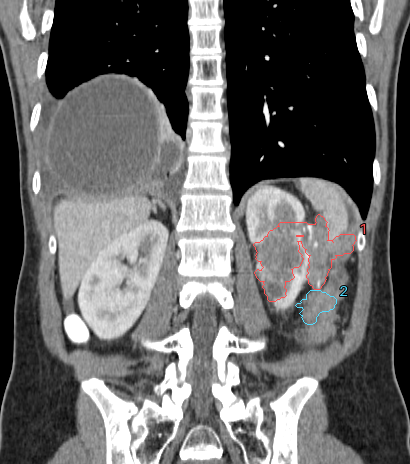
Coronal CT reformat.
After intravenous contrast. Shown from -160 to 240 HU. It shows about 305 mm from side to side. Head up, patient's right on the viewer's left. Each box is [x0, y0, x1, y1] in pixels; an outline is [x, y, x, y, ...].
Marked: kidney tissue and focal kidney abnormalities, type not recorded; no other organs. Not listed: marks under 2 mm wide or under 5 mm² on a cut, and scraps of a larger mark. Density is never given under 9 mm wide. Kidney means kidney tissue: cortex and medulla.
Right kidney [76, 220, 170, 341]. Left kidney tissue: in two parts, outline [266, 186, 276, 187, 294, 196, 303, 206, 305, 223, 281, 224, 280, 225, 282, 227, 271, 232, 269, 237, 266, 238, 263, 242, 260, 244, 254, 244, 250, 238, 248, 230, 247, 206, 251, 196, 257, 190] and outline [296, 240, 303, 240, 304, 246, 308, 248, 307, 252, 312, 255, 306, 267, 305, 282, 287, 310, 285, 312, 278, 312, 272, 301, 284, 295, 285, 290, 282, 288, 284, 285, 284, 281, 289, 280, 293, 277, 290, 268, 297, 266, 302, 259, 300, 256, 301, 256, 297, 252, 298, 247].
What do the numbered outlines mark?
1. 78 by 55 mm abnormality of the left kidney, lateral part, mean about 65 HU, hypodense to the adjacent parenchyma (130 HU).
2. The left kidney has an abnormality of 28 by 23 mm, about 65 HU inside, lower than the kidney tissue beside it (about 160 HU).